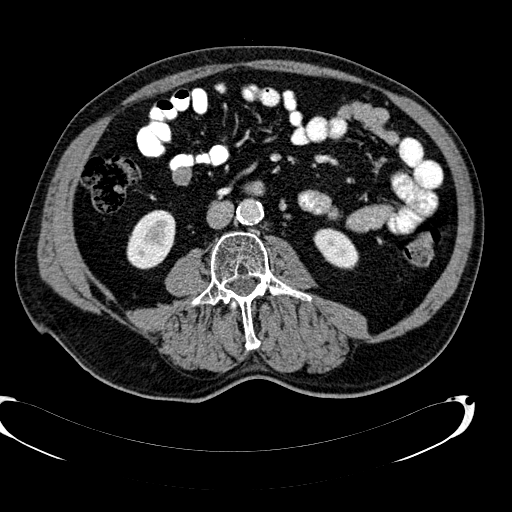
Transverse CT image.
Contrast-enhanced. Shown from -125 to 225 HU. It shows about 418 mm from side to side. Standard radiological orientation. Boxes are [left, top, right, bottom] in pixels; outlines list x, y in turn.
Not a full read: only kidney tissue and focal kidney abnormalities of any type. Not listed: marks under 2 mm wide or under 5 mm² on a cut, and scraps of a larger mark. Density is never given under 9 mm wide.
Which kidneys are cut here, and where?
Right kidney tissue: outline [158, 210, 169, 213, 175, 220, 174, 243, 171, 246, 167, 256, 157, 266, 146, 269, 138, 268, 132, 265, 130, 262, 129, 257, 127, 256, 127, 246, 129, 245, 132, 232, 134, 231, 137, 223, 147, 214]; the slice crosses its lower pole. Left kidney tissue: outline [329, 228, 338, 230, 339, 232, 347, 235, 349, 239, 352, 241, 359, 254, 359, 261, 355, 267, 341, 268, 334, 266, 330, 262, 328, 262, 323, 257, 321, 252, 317, 249, 314, 239, 315, 234, 318, 230]; the slice crosses its lower pole.
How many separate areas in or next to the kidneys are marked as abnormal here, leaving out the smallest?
None.
No lesion is recorded in either kidney on this cut.